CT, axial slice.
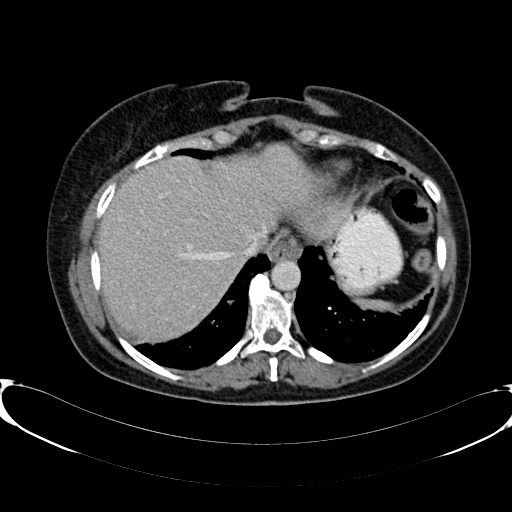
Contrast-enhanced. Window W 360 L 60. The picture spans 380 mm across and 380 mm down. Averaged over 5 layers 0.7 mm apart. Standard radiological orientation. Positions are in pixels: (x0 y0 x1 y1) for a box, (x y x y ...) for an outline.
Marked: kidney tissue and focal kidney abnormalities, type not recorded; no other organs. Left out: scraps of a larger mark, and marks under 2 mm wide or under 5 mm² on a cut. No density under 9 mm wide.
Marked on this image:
No kidney is on this slice, which lies about 3 cm above the level of the kidneys.